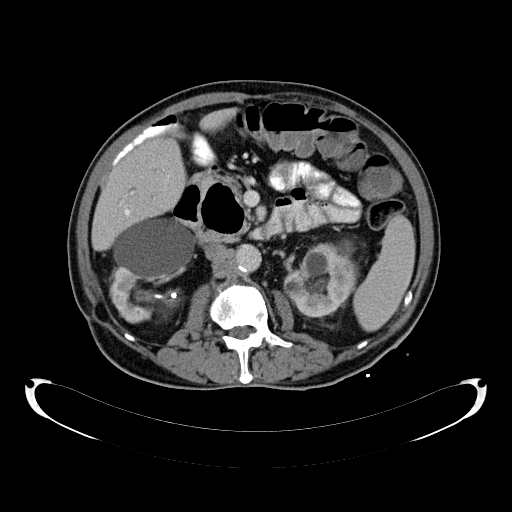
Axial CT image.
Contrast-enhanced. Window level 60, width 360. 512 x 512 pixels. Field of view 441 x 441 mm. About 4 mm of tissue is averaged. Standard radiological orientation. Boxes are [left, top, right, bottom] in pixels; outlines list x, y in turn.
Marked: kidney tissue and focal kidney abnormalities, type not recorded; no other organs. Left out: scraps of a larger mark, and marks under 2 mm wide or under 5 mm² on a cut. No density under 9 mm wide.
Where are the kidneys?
Right kidney tissue: in two parts, outline [118, 267, 126, 268, 138, 276, 135, 282, 135, 286, 130, 293, 130, 297, 137, 306, 148, 306, 151, 309, 152, 317, 150, 319, 139, 322, 137, 324, 130, 324, 123, 318, 121, 318, 119, 313, 111, 303, 109, 288, 113, 280, 113, 270, 116, 269, 117, 271] and outline [188, 259, 190, 261, 187, 264, 185, 269, 176, 277, 170, 280, 167, 280, 160, 284, 154, 284, 148, 280, 148, 278, 151, 277, 160, 277, 164, 275, 167, 275, 180, 268]. Left kidney tissue: outline [325, 242, 333, 242, 337, 244, 338, 252, 342, 256, 346, 257, 354, 255, 354, 260, 360, 266, 357, 279, 357, 286, 355, 290, 349, 294, 342, 305, 331, 313, 332, 315, 325, 315, 322, 317, 309, 317, 301, 314, 296, 309, 289, 298, 283, 295, 284, 278, 290, 271, 301, 267, 304, 255, 312, 246].
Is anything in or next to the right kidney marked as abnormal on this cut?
Yes. Lesion of the right kidney, 71 x 51 mm, outline [168, 218, 180, 222, 191, 232, 194, 238, 193, 253, 181, 268, 168, 275, 161, 277, 152, 277, 147, 279, 133, 274, 125, 268, 117, 266, 113, 256, 112, 245, 118, 235, 132, 224, 138, 223, 143, 220]; attenuation near 10 HU, close to water in density.
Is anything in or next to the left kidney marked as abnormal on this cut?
Yes. Lesion of the left kidney, at [285, 280, 297, 293]; seen only at its margin on this cut. 22 x 21 mm lesion of the left kidney, anterior part, at [305, 251, 329, 277]; about 5 HU inside, near water density, lower than the kidney tissue beside it (about 90 HU). Lesion of the left kidney, at [338, 239, 354, 257]; only its edge is cut here.